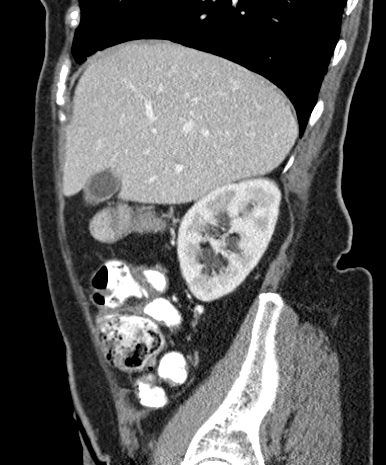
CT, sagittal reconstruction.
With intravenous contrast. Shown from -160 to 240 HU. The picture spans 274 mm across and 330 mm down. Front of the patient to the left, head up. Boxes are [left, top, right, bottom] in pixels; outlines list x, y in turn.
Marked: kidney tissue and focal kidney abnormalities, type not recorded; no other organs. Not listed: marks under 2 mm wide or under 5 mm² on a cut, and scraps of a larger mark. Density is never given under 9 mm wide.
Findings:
Right kidney tissue: in two parts, outline [250, 179, 268, 179, 270, 181, 273, 181, 282, 195, 276, 218, 276, 225, 273, 229, 271, 240, 265, 249, 265, 252, 259, 259, 258, 264, 233, 292, 220, 299, 210, 302, 203, 302, 193, 296, 183, 277, 180, 267, 178, 256, 178, 237, 179, 229, 183, 218, 190, 208, 200, 198, 210, 191, 223, 185, 236, 184] and [212, 234, 228, 254].